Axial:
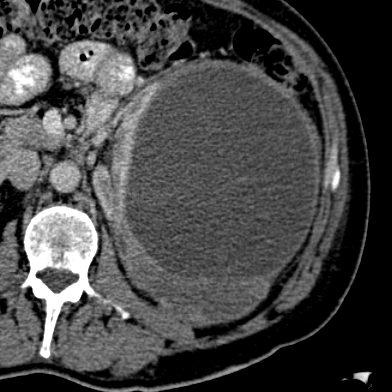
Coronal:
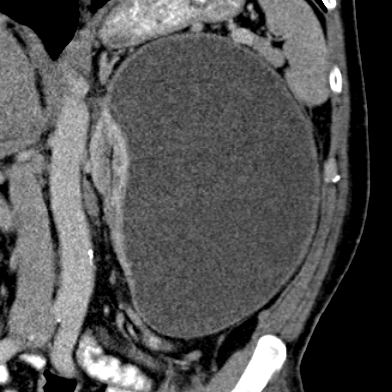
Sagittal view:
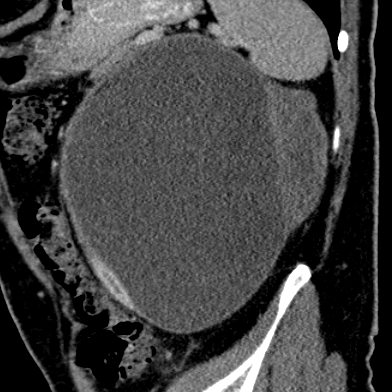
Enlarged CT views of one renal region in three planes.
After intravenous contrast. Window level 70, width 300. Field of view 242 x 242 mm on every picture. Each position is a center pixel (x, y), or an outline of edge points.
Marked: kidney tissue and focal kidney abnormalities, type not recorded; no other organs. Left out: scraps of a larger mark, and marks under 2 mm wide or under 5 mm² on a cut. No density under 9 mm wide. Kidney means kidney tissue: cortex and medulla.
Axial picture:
Left kidney tissue: outline (172, 66) (176, 67) (162, 79) (150, 93) (141, 110) (135, 126) (123, 185) (124, 221) (140, 244) (146, 256) (156, 265) (171, 272) (182, 280) (220, 286) (241, 282) (245, 280) (258, 279) (274, 272) (276, 273) (263, 295) (247, 313) (233, 321) (224, 324) (193, 325) (183, 322) (162, 308) (153, 299) (135, 285) (129, 277) (123, 265) (120, 253) (111, 234) (109, 225) (105, 217) (104, 210) (98, 199) (94, 187) (94, 173) (96, 173) (96, 166) (99, 166) (101, 164) (101, 161) (104, 160) (104, 163) (106, 163) (108, 142) (126, 107) (142, 85) (149, 79).
140 by 130 mm abnormality of the left kidney, outline (208, 60) (226, 60) (228, 62) (243, 64) (245, 66) (251, 66) (282, 87) (301, 106) (301, 109) (308, 118) (308, 120) (310, 121) (312, 125) (312, 133) (315, 136) (319, 154) (320, 188) (316, 213) (307, 230) (305, 239) (300, 245) (299, 250) (296, 254) (293, 253) (290, 255) (277, 271) (265, 277) (221, 286) (181, 280) (170, 272) (155, 265) (143, 253) (140, 245) (125, 225) (123, 216) (123, 184) (128, 155) (131, 148) (135, 125) (147, 97) (160, 80) (175, 68) (183, 65) (190, 65) (197, 62); mean about 15 HU, near water density.
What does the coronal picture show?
Left kidney tissue: outline (104, 107) (109, 109) (119, 123) (128, 145) (127, 168) (124, 177) (120, 208) (122, 214) (122, 226) (124, 231) (125, 251) (128, 257) (128, 265) (132, 270) (132, 273) (128, 276) (131, 279) (130, 284) (118, 263) (109, 237) (107, 200) (96, 187) (94, 181) (94, 171) (91, 164) (90, 144) (93, 137) (94, 129) (103, 113).
The left kidney has an abnormality of 189 by 135 mm, outline (191, 33) (208, 33) (219, 37) (224, 37) (252, 52) (271, 67) (278, 75) (310, 126) (312, 132) (319, 162) (319, 208) (317, 220) (310, 243) (299, 264) (281, 289) (272, 296) (266, 304) (256, 311) (246, 315) (239, 321) (229, 325) (216, 333) (188, 339) (171, 337) (160, 333) (155, 330) (152, 325) (133, 307) (132, 294) (130, 288) (131, 280) (128, 277) (128, 274) (132, 271) (128, 267) (128, 259) (125, 252) (122, 216) (120, 210) (124, 175) (127, 166) (128, 146) (120, 126) (107, 108) (106, 103) (119, 70) (126, 60) (138, 49) (149, 43) (155, 42) (168, 36).
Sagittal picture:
Left kidney tissue: in two parts, outline (82, 247) (99, 258) (105, 264) (105, 267) (107, 269) (109, 269) (110, 272) (115, 276) (116, 281) (122, 284) (123, 289) (127, 291) (128, 296) (133, 302) (132, 309) (106, 285) (88, 263) (81, 248) and outline (260, 75) (275, 82) (290, 87) (296, 90) (301, 95) (307, 94) (313, 96) (315, 99) (315, 110) (318, 114) (323, 128) (326, 130) (327, 174) (320, 192) (319, 201) (312, 212) (295, 230) (286, 206) (284, 196) (285, 178) (279, 166) (272, 146) (271, 128) (263, 105) (264, 85) (259, 78).
Abnormality of the left kidney, 186 by 148 mm, outline (185, 33) (197, 33) (203, 35) (234, 50) (243, 58) (243, 63) (254, 71) (264, 83) (264, 107) (271, 126) (273, 148) (285, 177) (284, 194) (287, 207) (294, 224) (294, 230) (264, 282) (260, 285) (260, 288) (244, 305) (224, 321) (207, 328) (191, 333) (171, 333) (141, 317) (132, 308) (133, 304) (130, 301) (126, 292) (122, 289) (121, 284) (116, 282) (115, 277) (107, 269) (105, 269) (104, 264) (100, 260) (87, 251) (79, 243) (75, 228) (74, 217) (65, 197) (62, 184) (60, 181) (59, 163) (69, 128) (81, 105) (89, 96) (92, 89) (114, 64) (132, 53) (139, 47) (143, 47) (165, 37) (171, 37).
Axial center (221, 173), coronal center (212, 186) and sagittal center (176, 183) show the same abnormality: left kidney, 132 mm wide, 145 mm deep and 189 mm tall on these cuts.